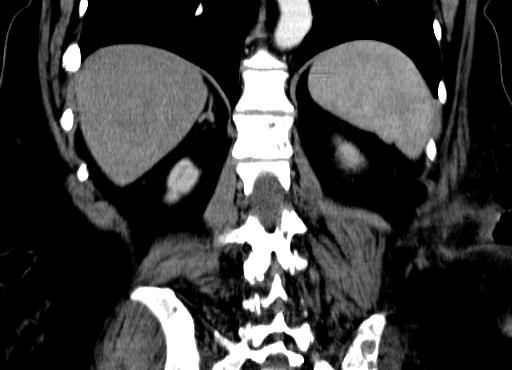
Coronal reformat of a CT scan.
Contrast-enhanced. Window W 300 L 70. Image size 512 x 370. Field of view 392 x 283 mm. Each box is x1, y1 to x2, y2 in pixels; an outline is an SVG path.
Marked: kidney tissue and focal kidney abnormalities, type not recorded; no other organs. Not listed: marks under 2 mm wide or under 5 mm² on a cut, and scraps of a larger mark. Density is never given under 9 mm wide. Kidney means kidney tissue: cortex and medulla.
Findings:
The right renal parenchyma is at x1=165 y1=157 x2=201 y2=204. Left kidney tissue: x1=333 y1=135 x2=364 y2=169.
No focal abnormality is recorded in either kidney on this cut.